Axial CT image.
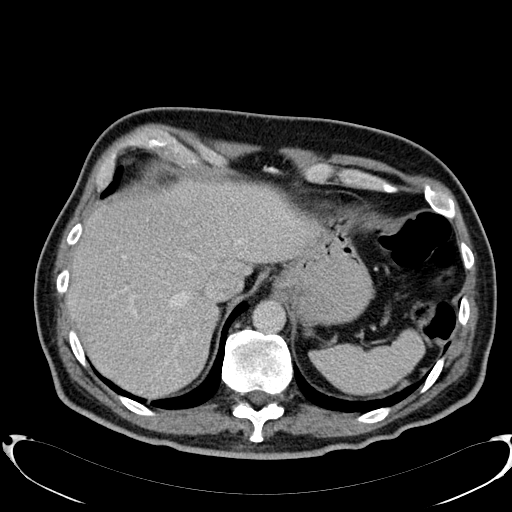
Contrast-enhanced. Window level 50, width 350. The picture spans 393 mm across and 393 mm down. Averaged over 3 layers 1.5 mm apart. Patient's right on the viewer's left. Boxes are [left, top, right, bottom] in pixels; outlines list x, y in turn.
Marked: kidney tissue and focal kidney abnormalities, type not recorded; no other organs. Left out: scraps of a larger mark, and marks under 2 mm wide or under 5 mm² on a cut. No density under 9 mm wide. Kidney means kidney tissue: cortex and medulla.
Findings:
This slice is about 4 cm above the level of the kidneys and shows no kidney.